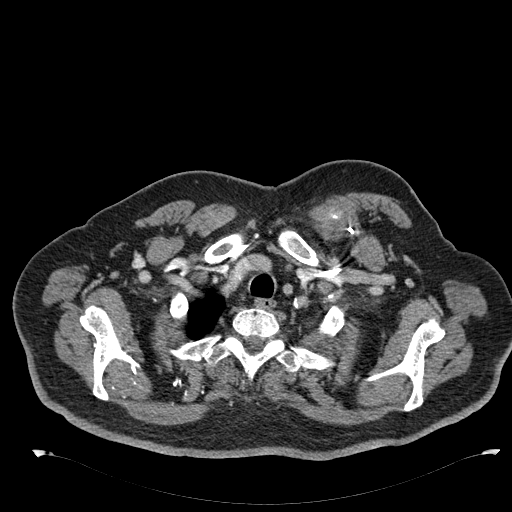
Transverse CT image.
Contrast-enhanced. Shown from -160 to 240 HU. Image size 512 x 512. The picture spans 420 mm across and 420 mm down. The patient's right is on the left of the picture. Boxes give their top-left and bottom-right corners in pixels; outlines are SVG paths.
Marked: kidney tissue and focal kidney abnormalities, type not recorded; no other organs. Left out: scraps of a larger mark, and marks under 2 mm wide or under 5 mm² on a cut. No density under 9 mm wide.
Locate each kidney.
No kidney is on this slice, which lies about 25 cm above the level of the kidneys.
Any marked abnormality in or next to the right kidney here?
No.
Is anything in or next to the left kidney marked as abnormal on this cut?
No.